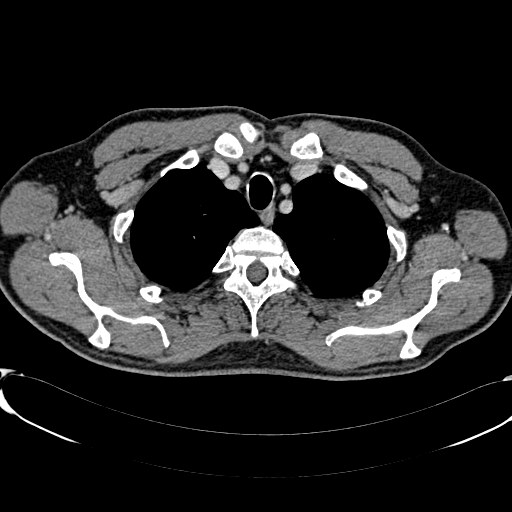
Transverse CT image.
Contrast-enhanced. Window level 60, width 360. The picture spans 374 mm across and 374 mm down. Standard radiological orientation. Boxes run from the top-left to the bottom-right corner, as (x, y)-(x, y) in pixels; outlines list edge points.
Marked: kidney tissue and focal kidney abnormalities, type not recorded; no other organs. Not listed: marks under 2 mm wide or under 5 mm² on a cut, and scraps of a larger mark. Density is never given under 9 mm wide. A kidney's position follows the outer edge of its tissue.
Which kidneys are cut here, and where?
No kidney is on this slice, which lies roughly 23 cm above the level of the kidneys.
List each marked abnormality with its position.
None.